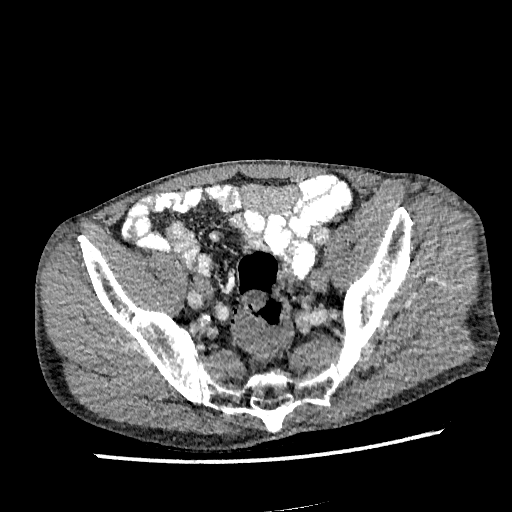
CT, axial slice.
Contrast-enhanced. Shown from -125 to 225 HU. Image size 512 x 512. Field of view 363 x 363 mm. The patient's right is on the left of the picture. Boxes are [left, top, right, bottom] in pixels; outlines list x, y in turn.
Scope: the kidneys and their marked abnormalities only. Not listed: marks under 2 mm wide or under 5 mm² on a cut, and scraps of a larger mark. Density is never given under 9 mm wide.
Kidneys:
No kidney is on this slice, which lies about 9 cm below the level of the kidneys.